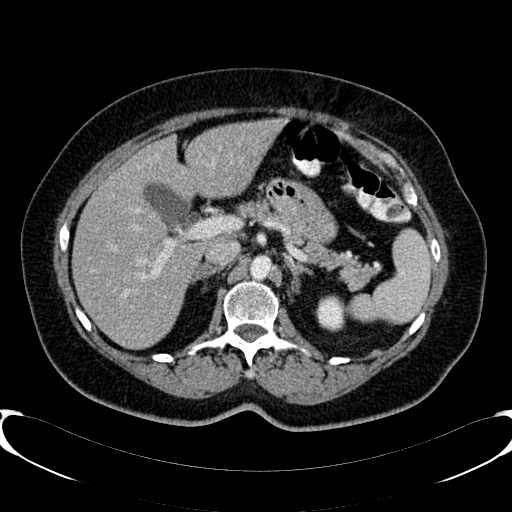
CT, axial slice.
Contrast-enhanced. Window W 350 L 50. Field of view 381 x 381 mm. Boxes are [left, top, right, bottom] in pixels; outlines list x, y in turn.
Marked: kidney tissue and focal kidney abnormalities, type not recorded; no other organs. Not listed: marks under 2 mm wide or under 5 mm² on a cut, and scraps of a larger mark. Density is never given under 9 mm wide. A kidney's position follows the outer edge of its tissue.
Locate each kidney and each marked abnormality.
The right kidney is not seen on this cut. Left kidney tissue: [315, 298, 345, 331], cut through its upper pole.
No focal abnormality is marked in the left kidney on this image.